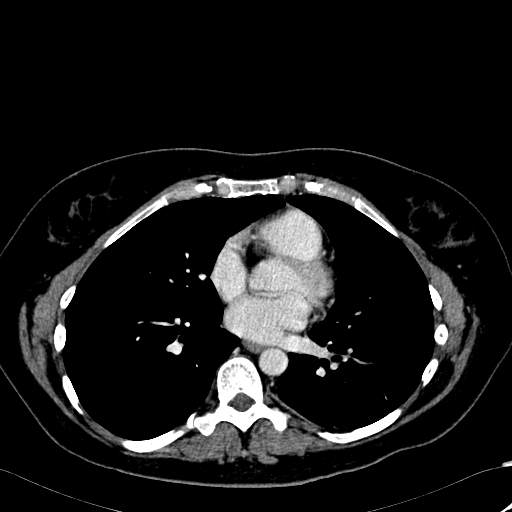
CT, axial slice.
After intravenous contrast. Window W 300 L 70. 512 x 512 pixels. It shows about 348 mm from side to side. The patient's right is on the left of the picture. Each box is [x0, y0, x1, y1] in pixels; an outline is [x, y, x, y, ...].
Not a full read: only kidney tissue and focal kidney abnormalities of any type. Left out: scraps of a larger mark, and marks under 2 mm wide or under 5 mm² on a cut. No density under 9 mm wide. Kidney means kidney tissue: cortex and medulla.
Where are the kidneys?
The slice lies above the level of the kidneys, by about 11 cm; no kidney tissue is cut.
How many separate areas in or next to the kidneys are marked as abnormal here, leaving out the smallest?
None.